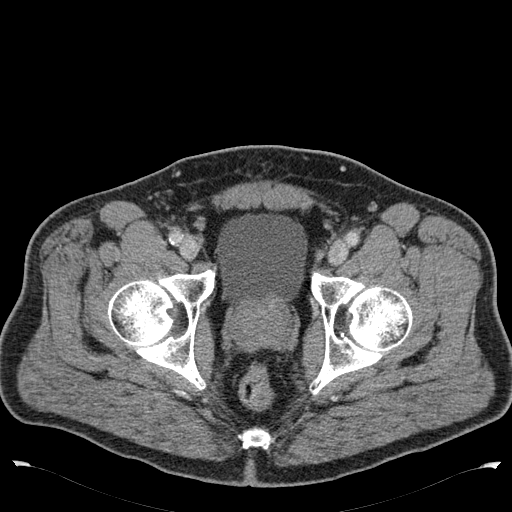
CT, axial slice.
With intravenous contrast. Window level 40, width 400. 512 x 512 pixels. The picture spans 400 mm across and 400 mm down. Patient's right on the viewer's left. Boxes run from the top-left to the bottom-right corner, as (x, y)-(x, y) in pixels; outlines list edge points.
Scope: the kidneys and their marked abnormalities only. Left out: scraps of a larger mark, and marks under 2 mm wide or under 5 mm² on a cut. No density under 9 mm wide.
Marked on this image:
This slice is about 17 cm below the level of the kidneys and shows no kidney.